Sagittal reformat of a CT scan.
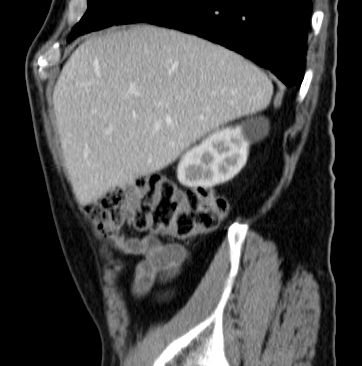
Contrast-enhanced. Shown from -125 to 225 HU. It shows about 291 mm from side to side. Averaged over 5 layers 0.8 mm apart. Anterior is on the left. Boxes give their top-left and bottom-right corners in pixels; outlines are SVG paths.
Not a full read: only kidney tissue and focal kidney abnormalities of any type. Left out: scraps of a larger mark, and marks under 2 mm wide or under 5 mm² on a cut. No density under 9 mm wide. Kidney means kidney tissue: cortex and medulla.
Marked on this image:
Right kidney tissue: outline M238 123L242 127L243 135L251 144L248 149L246 164L243 167V169L230 180L224 183H220L214 187H186L179 183L177 172L178 163L181 156L214 133L224 128L232 127Z.
24 x 21 mm focal abnormality of the right kidney, posterior part, outline M254 116H263L268 118L269 129L267 135L262 140L255 143H250L245 139L242 134L241 123L242 121H244L247 118H250Z; about 10 HU inside, near water density.